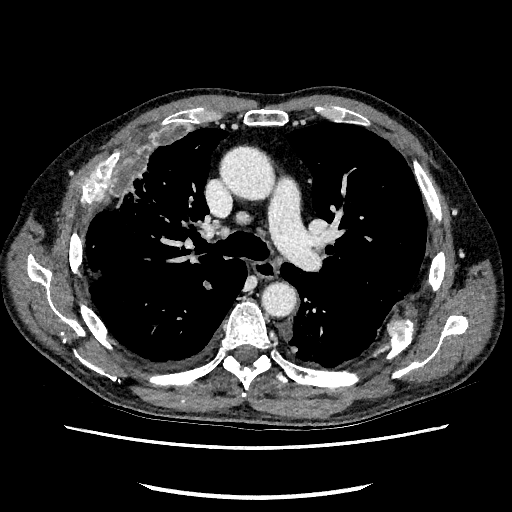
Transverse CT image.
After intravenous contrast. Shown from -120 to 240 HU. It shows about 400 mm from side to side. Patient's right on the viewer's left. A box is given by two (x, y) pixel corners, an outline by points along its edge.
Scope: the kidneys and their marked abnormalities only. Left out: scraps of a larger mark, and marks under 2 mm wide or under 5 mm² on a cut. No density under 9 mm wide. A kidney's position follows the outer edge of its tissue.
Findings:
This slice is about 15 cm above the level of the kidneys and shows no kidney.